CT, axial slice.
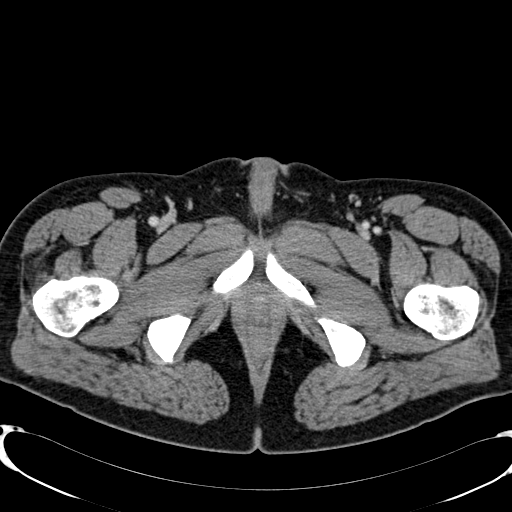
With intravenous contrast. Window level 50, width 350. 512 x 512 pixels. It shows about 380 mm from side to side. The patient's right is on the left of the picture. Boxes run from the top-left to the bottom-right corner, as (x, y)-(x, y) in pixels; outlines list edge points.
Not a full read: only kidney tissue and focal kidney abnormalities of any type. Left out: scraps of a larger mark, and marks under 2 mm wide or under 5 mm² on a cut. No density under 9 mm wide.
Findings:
The slice lies below the level of the kidneys, by about 26 cm; no kidney tissue is cut.